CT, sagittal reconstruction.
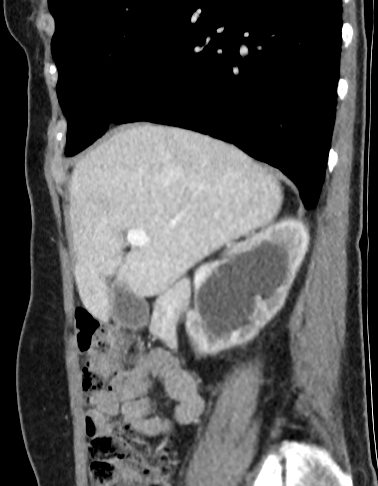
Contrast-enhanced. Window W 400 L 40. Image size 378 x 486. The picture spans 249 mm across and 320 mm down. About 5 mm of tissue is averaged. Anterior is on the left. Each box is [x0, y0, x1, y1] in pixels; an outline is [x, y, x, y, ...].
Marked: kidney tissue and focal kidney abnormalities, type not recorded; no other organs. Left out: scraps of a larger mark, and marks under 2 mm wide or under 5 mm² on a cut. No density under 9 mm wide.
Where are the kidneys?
Right kidney tissue: [184, 216, 311, 357].
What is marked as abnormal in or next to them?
No focal abnormality is marked in the right kidney on this image.